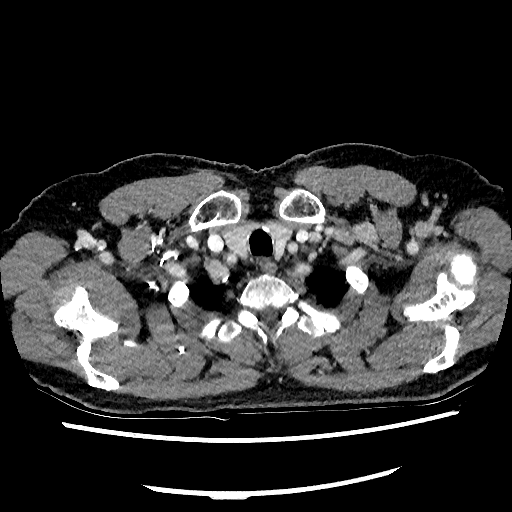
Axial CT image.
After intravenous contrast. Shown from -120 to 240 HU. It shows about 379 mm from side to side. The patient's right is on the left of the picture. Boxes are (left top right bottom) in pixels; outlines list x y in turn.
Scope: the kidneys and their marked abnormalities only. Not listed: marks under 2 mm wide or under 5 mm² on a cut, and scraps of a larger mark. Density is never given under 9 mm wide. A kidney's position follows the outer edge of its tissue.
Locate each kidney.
No kidney is on this slice, which lies about 27 cm above the level of the kidneys.
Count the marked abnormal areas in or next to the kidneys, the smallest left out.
None.